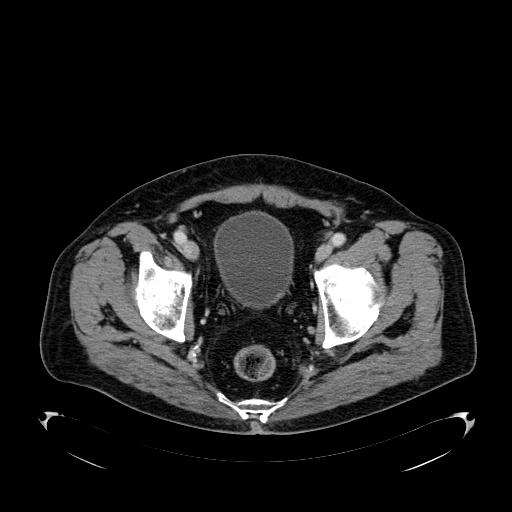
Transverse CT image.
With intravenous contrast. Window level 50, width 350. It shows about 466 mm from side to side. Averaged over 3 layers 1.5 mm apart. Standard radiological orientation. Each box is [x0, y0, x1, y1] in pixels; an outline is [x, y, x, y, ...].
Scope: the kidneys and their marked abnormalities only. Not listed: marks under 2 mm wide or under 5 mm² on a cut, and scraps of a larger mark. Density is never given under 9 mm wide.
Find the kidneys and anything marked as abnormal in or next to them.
The slice lies below the level of the kidneys, by about 18 cm; no kidney tissue is cut.